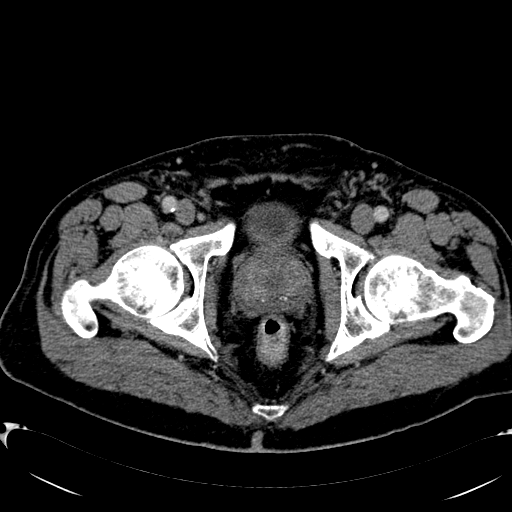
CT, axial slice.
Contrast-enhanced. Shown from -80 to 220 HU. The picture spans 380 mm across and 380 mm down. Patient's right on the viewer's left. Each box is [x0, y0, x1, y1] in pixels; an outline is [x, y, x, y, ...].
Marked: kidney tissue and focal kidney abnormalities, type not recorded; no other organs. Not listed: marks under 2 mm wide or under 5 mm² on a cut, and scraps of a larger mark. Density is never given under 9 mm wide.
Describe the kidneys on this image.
This slice is roughly 19 cm below the level of the kidney and shows no kidney.